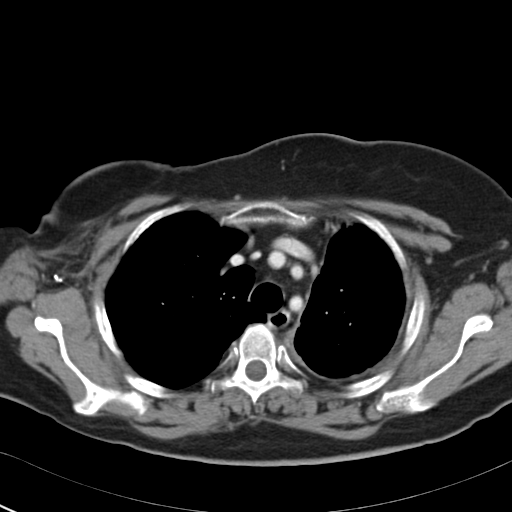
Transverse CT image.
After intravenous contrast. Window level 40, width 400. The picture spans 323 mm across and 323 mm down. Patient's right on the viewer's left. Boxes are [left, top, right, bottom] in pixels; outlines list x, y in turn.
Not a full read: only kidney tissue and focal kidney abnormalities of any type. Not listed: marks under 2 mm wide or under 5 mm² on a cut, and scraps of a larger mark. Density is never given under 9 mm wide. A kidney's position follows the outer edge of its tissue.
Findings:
This slice is roughly 21 cm above the level of the kidneys and shows no kidney.